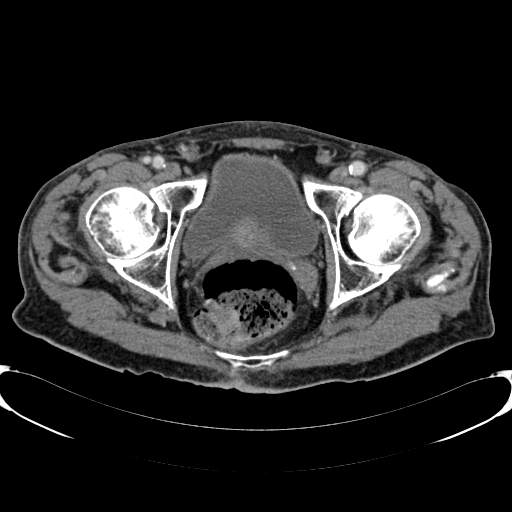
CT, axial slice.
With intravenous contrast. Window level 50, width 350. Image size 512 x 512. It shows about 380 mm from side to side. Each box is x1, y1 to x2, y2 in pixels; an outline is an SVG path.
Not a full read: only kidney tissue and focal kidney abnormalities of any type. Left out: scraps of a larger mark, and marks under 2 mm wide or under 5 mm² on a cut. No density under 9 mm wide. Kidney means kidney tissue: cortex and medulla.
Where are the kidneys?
This slice is roughly 19 cm below the level of the kidneys and shows no kidney.
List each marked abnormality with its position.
None.